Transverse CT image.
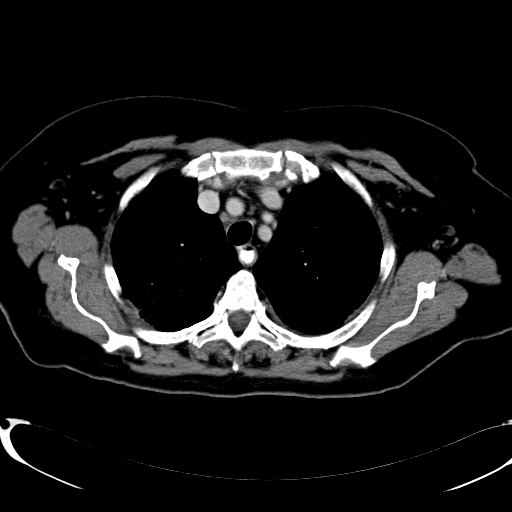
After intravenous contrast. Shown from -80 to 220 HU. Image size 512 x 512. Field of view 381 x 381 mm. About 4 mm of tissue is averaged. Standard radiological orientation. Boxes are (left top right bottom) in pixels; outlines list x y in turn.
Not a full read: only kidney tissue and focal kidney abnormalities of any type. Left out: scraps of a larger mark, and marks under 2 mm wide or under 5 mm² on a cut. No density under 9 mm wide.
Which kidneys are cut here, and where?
This slice is roughly 20 cm above the level of the kidneys and shows no kidney.
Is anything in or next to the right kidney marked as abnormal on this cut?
No.
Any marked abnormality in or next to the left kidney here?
No.